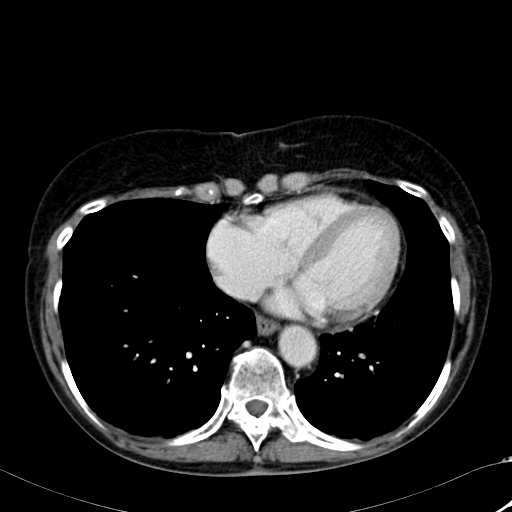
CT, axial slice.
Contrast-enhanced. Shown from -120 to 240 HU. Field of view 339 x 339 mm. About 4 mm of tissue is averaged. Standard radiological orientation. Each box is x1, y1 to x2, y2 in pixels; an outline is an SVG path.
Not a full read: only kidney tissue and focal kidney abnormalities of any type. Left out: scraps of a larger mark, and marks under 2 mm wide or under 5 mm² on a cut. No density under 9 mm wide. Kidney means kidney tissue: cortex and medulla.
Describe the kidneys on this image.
This slice is about 7 cm above the level of the kidney and shows no kidney.